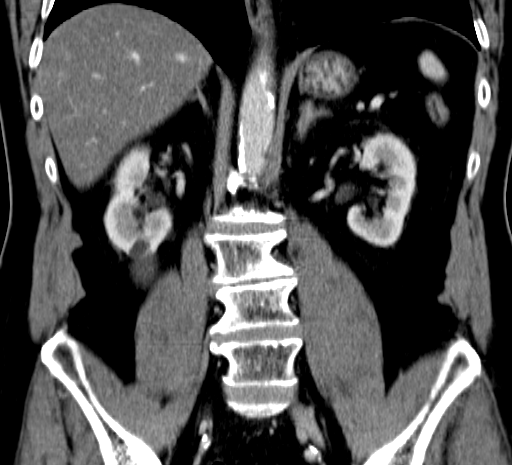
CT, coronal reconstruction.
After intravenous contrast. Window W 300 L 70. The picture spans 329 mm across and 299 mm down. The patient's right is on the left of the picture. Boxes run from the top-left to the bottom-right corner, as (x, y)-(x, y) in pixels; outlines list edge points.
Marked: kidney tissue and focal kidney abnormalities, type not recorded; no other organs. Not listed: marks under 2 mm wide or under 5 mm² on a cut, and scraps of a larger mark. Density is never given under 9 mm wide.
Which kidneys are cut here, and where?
Right kidney tissue: outline (136, 148) (146, 148) (149, 150) (147, 156) (148, 174) (147, 177) (140, 184) (135, 186) (134, 196) (139, 199) (141, 209) (135, 210) (133, 213) (137, 219) (142, 220) (145, 215) (151, 215) (160, 210) (166, 210) (168, 211) (171, 220) (171, 230) (169, 234) (161, 242) (158, 249) (155, 252) (151, 250) (151, 244) (149, 241) (144, 237) (140, 236) (134, 242) (130, 254) (127, 254) (110, 240) (107, 227) (105, 224) (105, 217) (108, 211) (110, 199) (112, 196) (116, 194) (116, 179) (118, 176) (119, 168) (121, 164) (125, 161) (125, 157) (133, 149). Left kidney (345, 132)-(419, 249).
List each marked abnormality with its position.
- 32 mm lesion of the right kidney, lower pole, at (129, 235)-(159, 287); about 15 HU inside, lower than the kidney tissue beside it (about 120 HU).